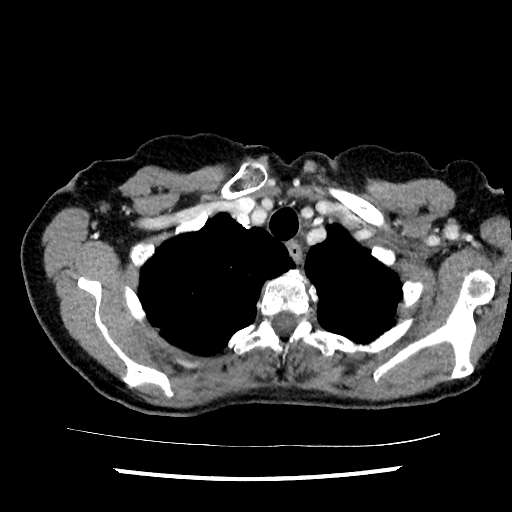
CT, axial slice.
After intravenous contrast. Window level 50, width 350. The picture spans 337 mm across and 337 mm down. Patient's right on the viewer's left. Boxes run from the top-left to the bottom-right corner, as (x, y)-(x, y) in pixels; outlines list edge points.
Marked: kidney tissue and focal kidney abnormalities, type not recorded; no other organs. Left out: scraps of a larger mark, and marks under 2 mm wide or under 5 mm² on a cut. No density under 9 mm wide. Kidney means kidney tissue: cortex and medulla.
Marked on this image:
The slice lies above the level of the kidneys, by roughly 24 cm; no kidney tissue is cut.